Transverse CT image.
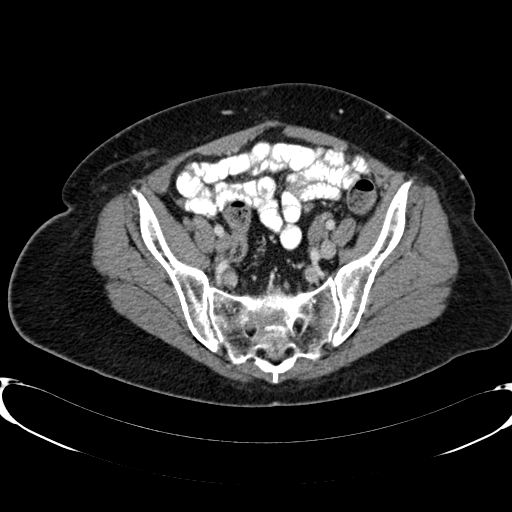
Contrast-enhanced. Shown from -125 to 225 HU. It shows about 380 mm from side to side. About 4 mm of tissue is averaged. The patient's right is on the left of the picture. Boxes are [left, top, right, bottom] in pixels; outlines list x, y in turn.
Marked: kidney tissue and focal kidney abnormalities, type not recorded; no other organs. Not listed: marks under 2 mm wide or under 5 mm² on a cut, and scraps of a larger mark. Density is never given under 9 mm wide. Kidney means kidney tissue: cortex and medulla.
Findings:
The slice lies below the level of the kidneys, by roughly 9 cm; no kidney tissue is cut.